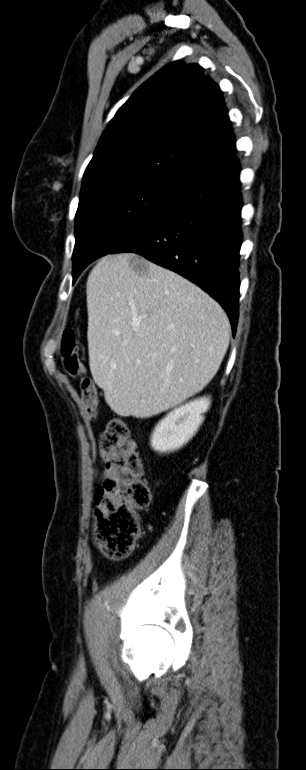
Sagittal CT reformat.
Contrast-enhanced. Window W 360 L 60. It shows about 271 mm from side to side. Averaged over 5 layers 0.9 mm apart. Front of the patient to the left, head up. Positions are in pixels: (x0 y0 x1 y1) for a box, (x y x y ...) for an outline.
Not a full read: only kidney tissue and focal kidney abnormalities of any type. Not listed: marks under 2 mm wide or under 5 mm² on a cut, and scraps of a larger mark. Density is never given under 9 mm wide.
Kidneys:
Right kidney tissue: outline (199 398 208 398 209 406 203 415 203 420 200 423 195 434 187 442 174 450 165 452 156 451 152 446 152 435 156 425 173 409).
No focal abnormality is recorded in the right kidney on this cut.